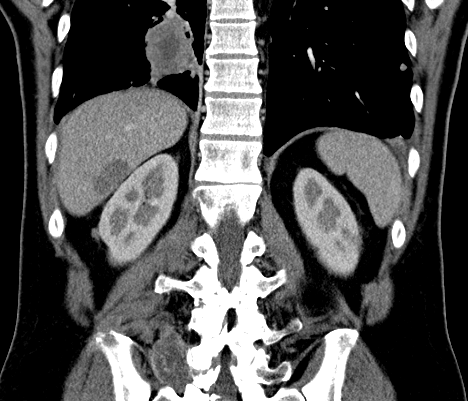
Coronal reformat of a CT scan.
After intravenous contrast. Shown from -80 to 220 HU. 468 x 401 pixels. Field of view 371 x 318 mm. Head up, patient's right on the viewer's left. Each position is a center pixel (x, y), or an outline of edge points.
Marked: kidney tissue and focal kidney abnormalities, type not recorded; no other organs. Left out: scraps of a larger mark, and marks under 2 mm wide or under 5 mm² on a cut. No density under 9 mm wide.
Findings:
Right kidney tissue: outline (158, 154) (171, 155) (177, 162) (179, 168) (177, 194) (175, 201) (171, 207) (171, 213) (151, 244) (140, 256) (128, 261) (116, 261) (108, 255) (108, 247) (100, 237) (101, 232) (98, 226) (104, 207) (136, 169). Left kidney tissue: outline (304, 168) (312, 168) (325, 177) (346, 200) (349, 208) (356, 217) (356, 222) (360, 230) (361, 247) (359, 259) (350, 276) (339, 275) (336, 272) (333, 272) (317, 258) (317, 252) (308, 241) (308, 237) (296, 216) (294, 183) (299, 172).
The right kidney has a lesion of 8 x 7 mm, lateral part, at center (96, 232). Right renal lesion, at point (96, 237); drawn on only a few slices.
No lesion is recorded in the left kidney on this cut.
Summary: two marked lesions.